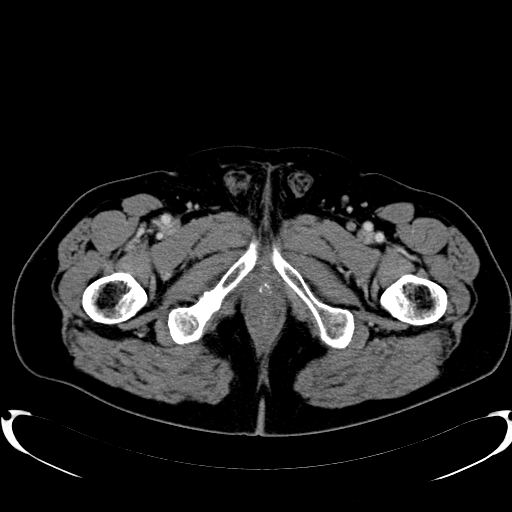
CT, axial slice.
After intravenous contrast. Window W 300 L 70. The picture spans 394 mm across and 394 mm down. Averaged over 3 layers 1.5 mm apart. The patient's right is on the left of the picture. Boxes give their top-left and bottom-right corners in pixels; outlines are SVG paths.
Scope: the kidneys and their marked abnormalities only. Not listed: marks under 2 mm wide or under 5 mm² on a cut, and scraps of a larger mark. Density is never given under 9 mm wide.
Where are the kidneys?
No kidney is on this slice, which lies roughly 22 cm below the level of the kidneys.
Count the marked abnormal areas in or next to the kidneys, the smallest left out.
None.